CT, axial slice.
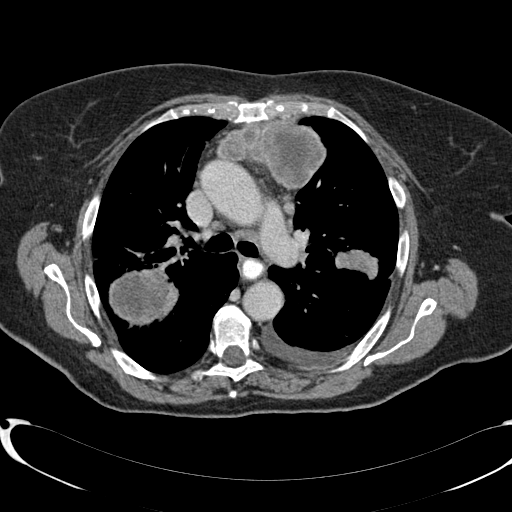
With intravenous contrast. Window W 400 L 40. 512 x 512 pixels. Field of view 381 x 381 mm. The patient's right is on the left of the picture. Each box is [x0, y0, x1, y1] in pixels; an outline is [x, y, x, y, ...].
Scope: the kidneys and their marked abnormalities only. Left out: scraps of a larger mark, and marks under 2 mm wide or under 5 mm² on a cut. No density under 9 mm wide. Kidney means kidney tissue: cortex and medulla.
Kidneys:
This slice is roughly 16 cm above the level of the kidneys and shows no kidney.